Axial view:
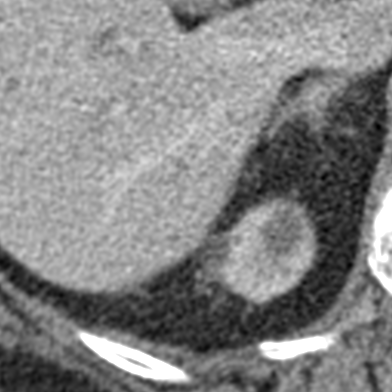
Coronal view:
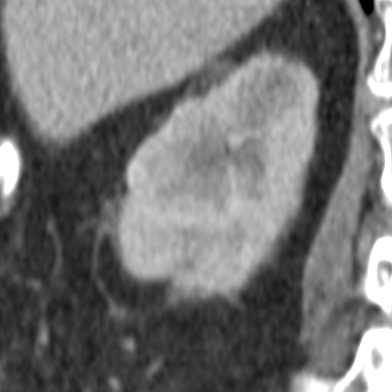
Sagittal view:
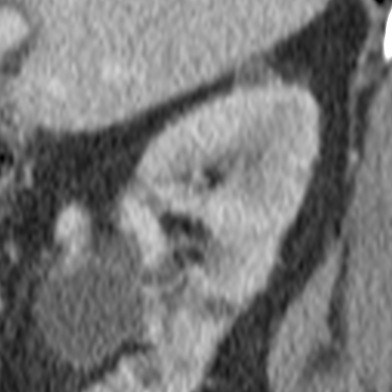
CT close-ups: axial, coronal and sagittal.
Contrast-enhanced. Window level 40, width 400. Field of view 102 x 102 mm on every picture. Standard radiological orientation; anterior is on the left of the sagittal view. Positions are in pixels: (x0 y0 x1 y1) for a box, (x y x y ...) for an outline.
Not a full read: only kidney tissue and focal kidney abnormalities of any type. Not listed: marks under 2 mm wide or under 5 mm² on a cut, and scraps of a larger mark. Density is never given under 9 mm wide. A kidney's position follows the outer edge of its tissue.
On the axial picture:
Right kidney tissue: outline (275 198 291 198 292 202 293 200 300 201 312 211 315 250 312 262 306 269 306 274 298 279 292 288 277 294 271 303 252 303 248 297 234 294 220 287 218 279 223 276 223 267 229 258 231 240 227 233 235 224 236 217 239 217 248 208 258 207 261 202 271 201), at the level of its upper pole.
Lesion of the right kidney, lateral part, 13 x 8 mm, at (197 233 233 284). 14 x 11 mm lesion of the right kidney, at (261 202 308 259); attenuation near 25 HU, hypodense to the adjacent parenchyma (105 HU).
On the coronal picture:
Right kidney tissue: outline (253 51 290 52 298 61 306 64 315 82 315 127 301 196 296 210 279 236 271 255 243 286 227 297 213 295 204 298 188 298 176 288 162 287 153 282 122 255 119 237 120 225 125 220 120 215 130 176 131 161 139 146 149 139 155 128 184 98 197 95 205 86 224 84 232 70 241 66 245 58).
Lesion of the right kidney, lateral part, 11 x 8 mm, at (93 195 128 237). Lesion of the right kidney, at (180 258 196 271); seen only at its margin on this cut. The right kidney has a lesion of 12 x 7 mm, upper pole, at (197 60 243 87). Right renal lesion, at (248 158 268 173); smaller than 5 mm in this plane. Lesion of the right kidney, at (263 73 298 95); seen only at its margin on this cut.
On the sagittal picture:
Right kidney tissue: outline (277 79 284 80 290 85 304 86 318 105 319 140 300 204 282 237 278 254 259 292 247 302 241 311 222 294 192 295 195 312 199 316 212 321 231 320 235 323 229 336 218 342 217 354 209 364 196 391 88 391 90 386 98 384 113 372 123 356 136 351 147 340 154 338 162 312 180 289 190 269 201 255 207 239 199 221 198 200 208 190 213 169 201 168 182 192 172 192 167 189 153 188 138 170 140 159 155 136 170 121 177 119 186 111 225 94 235 86 268 85) (cut off by the picture's edge).
7 x 6 mm lesion of the right kidney, at (136 362 164 389). 13 x 8 mm lesion of the right kidney, at (189 291 240 324). 12 x 7 mm lesion of the right kidney, upper pole, at (232 60 282 88).
Axial (197 233 233 284), coronal (197 60 243 87) and sagittal (232 60 282 88) show the same lesion: right kidney, upper pole, 11 x 12 x 6 mm (transverse x AP x craniocaudal).